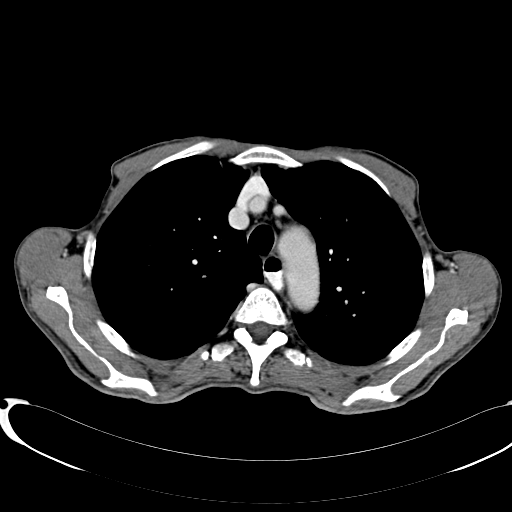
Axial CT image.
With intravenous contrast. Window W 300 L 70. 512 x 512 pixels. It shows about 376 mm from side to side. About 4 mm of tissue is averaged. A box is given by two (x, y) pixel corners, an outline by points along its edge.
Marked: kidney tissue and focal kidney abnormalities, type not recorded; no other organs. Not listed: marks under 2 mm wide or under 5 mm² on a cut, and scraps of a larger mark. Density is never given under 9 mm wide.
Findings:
No kidney is on this slice, which lies about 19 cm above the level of the kidneys.